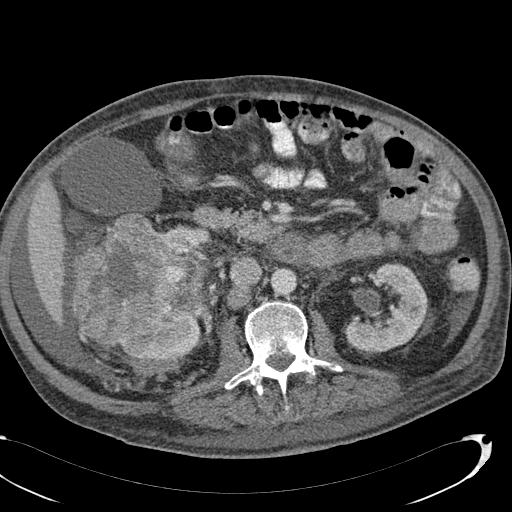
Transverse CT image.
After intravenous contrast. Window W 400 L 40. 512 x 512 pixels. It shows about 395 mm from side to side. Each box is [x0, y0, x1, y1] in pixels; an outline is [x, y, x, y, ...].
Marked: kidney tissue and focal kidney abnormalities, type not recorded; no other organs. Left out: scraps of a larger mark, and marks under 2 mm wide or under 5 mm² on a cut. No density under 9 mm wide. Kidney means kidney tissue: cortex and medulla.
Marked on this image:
Right kidney tissue: in two parts, outline [180, 304, 195, 316, 198, 324, 198, 330, 200, 333, 199, 345, 192, 354, 182, 361, 181, 364, 178, 364, 176, 359, 133, 359, 109, 345, 118, 344, 123, 349, 138, 351, 144, 349, 147, 345, 150, 335, 158, 327, 164, 325, 170, 320, 175, 319, 178, 316, 181, 309] and outline [178, 227, 186, 227, 190, 229, 199, 228, 204, 230, 208, 235, 207, 242, 199, 253, 188, 263, 181, 255, 176, 252, 174, 245, 169, 240, 165, 239, 156, 233, 157, 230, 162, 233, 164, 233]. Left kidney tissue: [344, 262, 430, 355]; the slice crosses its interpolar region.
The right kidney has an abnormality of 106 mm, outline [127, 213, 139, 213, 146, 218, 159, 235, 170, 240, 174, 244, 176, 251, 186, 259, 189, 267, 188, 281, 186, 289, 180, 300, 181, 310, 178, 317, 176, 319, 169, 321, 165, 325, 159, 327, 150, 336, 145, 349, 140, 351, 122, 349, 117, 344, 104, 344, 100, 342, 93, 342, 83, 337, 79, 333, 78, 322, 76, 318, 73, 316, 71, 304, 74, 257, 84, 250, 88, 250, 93, 246, 98, 246, 104, 238, 104, 232, 113, 221, 118, 216]; about 55 HU inside, lower than the kidney tissue beside it (about 85 HU). The right kidney has an abnormality of 38 mm, at [128, 357, 180, 379]; mean about 40 HU, lower than the kidney tissue beside it (about 95 HU). The left kidney has an abnormality of 6 mm, lateral part, at [410, 305, 420, 313].
Impression: three separate marked areas on this image; the largest, on the right, measures 106 mm.